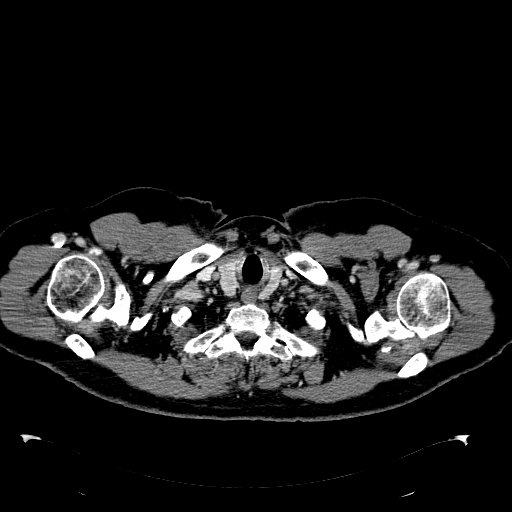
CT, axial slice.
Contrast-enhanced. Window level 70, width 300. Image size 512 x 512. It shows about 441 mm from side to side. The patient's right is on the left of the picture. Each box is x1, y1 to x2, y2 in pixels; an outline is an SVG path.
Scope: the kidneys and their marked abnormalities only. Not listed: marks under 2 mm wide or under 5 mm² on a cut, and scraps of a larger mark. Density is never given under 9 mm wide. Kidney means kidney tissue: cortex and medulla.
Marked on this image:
The slice lies above the level of the kidneys, by roughly 24 cm; no kidney tissue is cut.